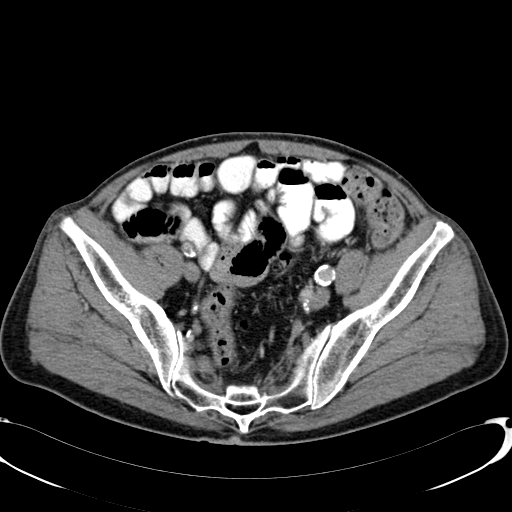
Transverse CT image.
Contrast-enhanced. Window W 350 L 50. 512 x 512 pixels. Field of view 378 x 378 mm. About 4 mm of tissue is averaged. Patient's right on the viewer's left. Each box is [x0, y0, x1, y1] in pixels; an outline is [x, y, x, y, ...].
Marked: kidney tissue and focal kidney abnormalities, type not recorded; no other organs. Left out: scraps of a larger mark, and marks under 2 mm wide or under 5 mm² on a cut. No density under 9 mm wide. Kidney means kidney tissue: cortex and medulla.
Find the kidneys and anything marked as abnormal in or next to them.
This slice is roughly 7 cm below the level of the kidneys and shows no kidney.